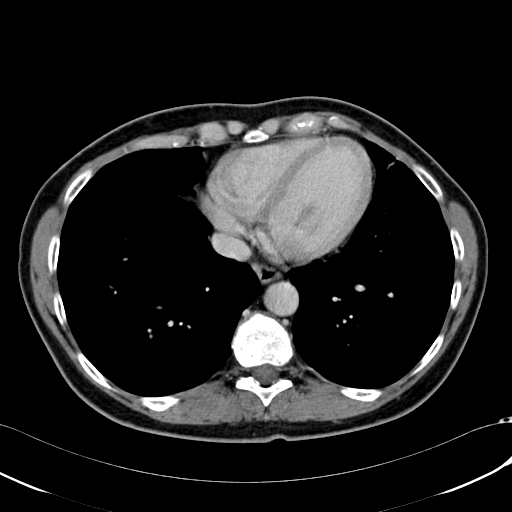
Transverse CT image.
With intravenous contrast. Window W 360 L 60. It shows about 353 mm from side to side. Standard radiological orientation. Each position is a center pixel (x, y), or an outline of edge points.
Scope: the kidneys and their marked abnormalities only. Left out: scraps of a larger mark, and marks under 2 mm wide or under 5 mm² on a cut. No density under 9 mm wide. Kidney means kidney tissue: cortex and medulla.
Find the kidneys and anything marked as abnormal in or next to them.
The slice lies above the level of the kidneys, by about 6 cm; no kidney tissue is cut.